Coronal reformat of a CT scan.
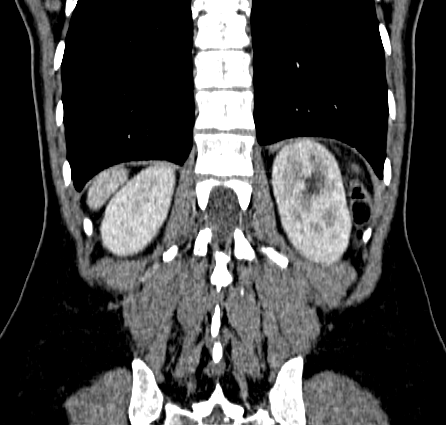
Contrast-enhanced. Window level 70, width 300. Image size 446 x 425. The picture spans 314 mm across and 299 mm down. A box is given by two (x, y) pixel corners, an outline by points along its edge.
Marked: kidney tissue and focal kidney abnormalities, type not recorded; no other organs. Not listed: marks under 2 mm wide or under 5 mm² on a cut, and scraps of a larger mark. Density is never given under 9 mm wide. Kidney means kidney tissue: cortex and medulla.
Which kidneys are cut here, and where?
Right kidney (100, 160)-(177, 256). The left renal parenchyma is at (269, 139)-(354, 267).
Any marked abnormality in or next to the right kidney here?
No. No focal abnormality is marked in the right kidney on this image.
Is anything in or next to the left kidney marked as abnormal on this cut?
No. The left kidney shows no marked lesion here.